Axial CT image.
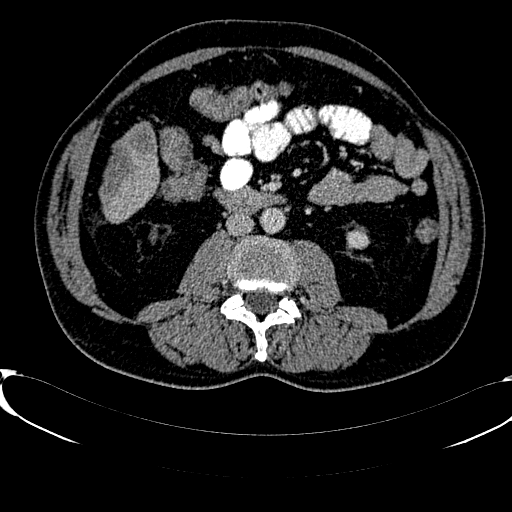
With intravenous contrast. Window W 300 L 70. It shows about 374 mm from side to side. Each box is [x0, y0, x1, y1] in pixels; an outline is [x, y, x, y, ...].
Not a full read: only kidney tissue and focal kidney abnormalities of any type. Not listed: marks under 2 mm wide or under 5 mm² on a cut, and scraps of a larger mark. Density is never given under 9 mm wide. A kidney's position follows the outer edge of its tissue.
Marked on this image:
The right renal parenchyma is at [147, 231, 164, 247]. Left kidney tissue: outline [349, 231, 360, 231, 361, 233, 366, 233, 370, 237, 370, 244, 366, 248, 362, 249, 360, 251, 359, 249, 352, 248, 351, 246, 348, 245, 348, 241, 346, 240, 346, 235, 348, 234]; the slice crosses its lower third.
No focal abnormality is marked in either kidney on this image.